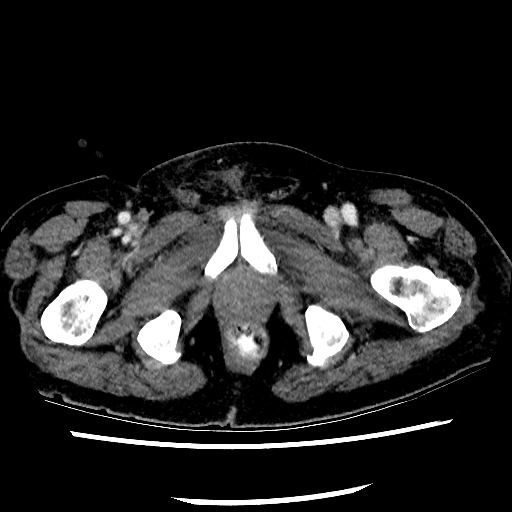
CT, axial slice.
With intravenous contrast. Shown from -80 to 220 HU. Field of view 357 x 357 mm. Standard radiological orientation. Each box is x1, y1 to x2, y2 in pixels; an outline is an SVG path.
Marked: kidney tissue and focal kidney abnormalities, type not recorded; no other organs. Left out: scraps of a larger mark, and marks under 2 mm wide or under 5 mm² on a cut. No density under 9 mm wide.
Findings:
This slice is roughly 15 cm below the level of the kidneys and shows no kidney.